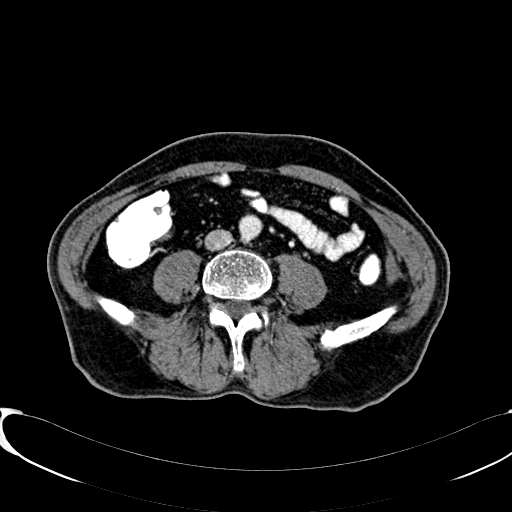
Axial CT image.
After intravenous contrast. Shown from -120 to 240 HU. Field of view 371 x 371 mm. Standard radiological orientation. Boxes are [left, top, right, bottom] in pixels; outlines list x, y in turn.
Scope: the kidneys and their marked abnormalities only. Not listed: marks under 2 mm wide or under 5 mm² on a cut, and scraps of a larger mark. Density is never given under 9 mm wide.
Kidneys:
The slice lies below the level of the kidneys, by roughly 4 cm; no kidney tissue is cut.